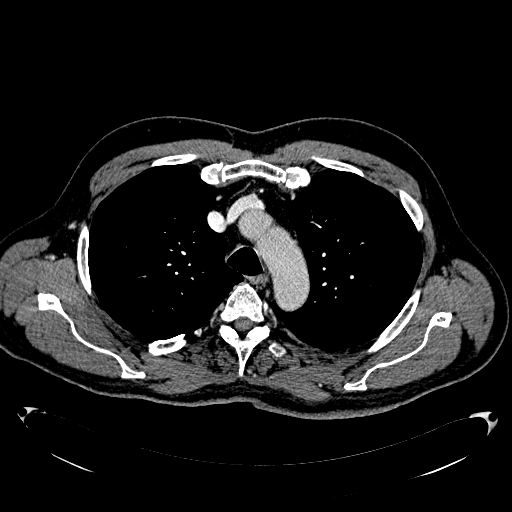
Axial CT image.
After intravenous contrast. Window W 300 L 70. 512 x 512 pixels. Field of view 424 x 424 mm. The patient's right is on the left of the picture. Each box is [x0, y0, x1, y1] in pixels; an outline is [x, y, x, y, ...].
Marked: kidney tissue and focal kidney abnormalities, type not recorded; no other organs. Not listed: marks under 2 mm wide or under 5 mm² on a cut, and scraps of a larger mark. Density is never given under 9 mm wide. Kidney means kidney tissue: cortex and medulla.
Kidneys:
No kidney is on this slice, which lies roughly 21 cm above the level of the kidney.